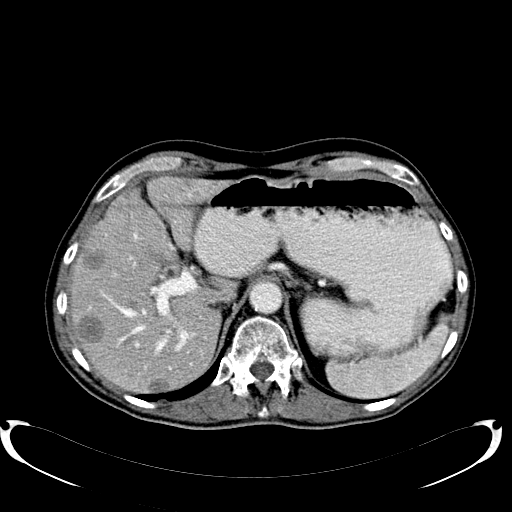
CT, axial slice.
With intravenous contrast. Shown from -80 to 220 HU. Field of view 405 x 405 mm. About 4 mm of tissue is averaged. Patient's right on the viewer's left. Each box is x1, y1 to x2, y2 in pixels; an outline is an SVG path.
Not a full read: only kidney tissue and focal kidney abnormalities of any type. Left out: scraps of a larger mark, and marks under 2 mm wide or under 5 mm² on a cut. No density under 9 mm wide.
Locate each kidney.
No kidney is on this slice, which lies about 3 cm above the level of the kidney.
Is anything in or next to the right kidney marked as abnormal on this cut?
No.
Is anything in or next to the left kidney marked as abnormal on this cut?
No.